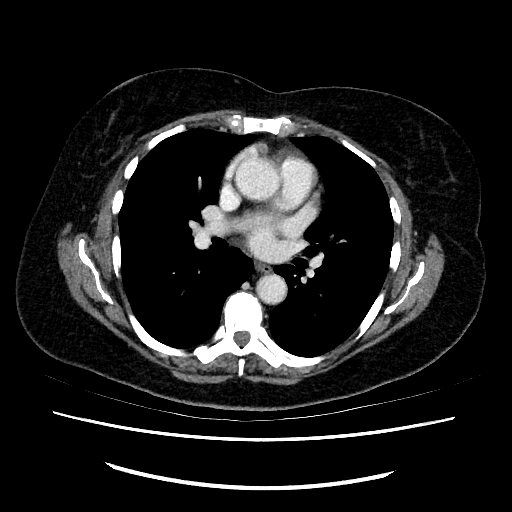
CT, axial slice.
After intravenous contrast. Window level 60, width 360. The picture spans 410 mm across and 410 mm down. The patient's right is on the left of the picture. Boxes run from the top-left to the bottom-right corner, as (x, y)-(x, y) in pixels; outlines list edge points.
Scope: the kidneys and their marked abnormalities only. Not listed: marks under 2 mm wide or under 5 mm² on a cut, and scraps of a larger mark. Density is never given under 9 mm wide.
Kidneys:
The slice lies above the level of the kidneys, by roughly 12 cm; no kidney tissue is cut.